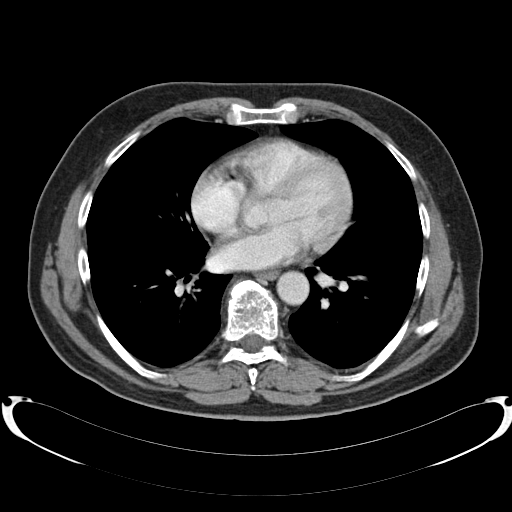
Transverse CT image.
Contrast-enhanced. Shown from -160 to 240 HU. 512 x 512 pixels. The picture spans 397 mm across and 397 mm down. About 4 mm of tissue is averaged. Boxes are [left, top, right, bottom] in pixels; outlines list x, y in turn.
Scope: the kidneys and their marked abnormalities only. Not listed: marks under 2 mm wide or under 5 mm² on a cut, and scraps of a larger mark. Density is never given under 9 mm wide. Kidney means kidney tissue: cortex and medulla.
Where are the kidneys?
The slice lies above the level of the kidneys, by roughly 12 cm; no kidney tissue is cut.
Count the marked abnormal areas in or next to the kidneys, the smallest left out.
None.